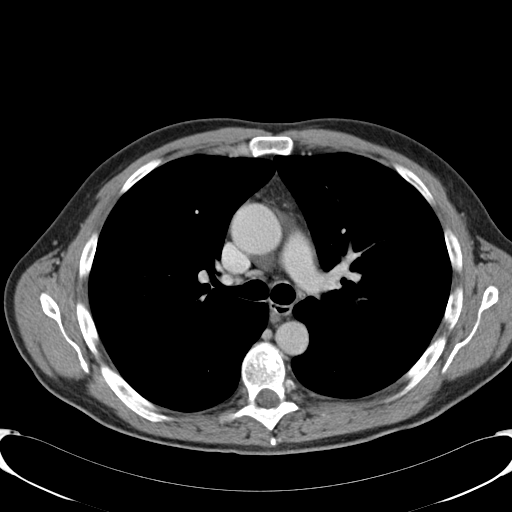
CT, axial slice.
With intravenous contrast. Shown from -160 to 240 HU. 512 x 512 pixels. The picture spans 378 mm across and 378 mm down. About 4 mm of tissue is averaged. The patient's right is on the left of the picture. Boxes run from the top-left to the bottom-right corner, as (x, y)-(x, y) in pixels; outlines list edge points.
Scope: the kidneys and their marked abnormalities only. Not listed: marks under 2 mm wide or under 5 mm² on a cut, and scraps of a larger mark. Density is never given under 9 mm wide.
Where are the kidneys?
This slice is roughly 18 cm above the level of the kidney and shows no kidney.
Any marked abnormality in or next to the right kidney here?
No.
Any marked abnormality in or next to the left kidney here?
No.